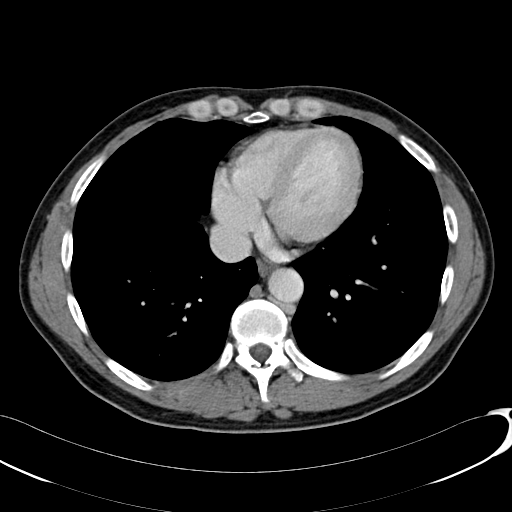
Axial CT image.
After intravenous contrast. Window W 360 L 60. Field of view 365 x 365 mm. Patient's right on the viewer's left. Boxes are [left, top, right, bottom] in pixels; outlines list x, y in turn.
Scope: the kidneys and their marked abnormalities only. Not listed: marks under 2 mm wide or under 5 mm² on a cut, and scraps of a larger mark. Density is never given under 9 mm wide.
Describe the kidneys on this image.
The slice lies above the level of the kidneys, by roughly 8 cm; no kidney tissue is cut.